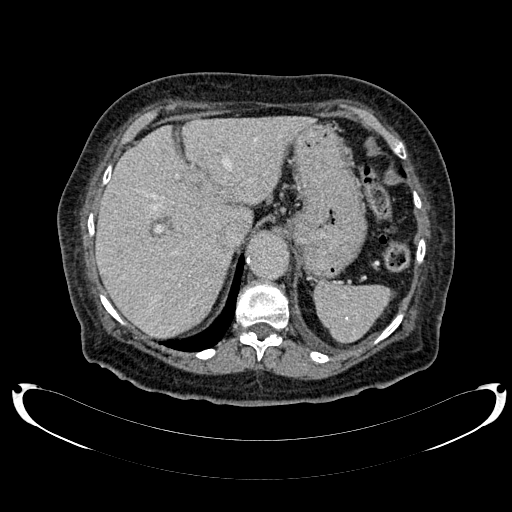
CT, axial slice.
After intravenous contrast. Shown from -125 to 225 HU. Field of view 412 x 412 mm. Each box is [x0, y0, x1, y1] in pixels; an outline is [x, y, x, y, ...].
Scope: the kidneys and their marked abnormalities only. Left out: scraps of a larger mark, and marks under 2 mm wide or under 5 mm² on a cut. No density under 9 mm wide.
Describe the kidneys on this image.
No kidney is on this slice, which lies less than 3 cm above the level of the kidneys.